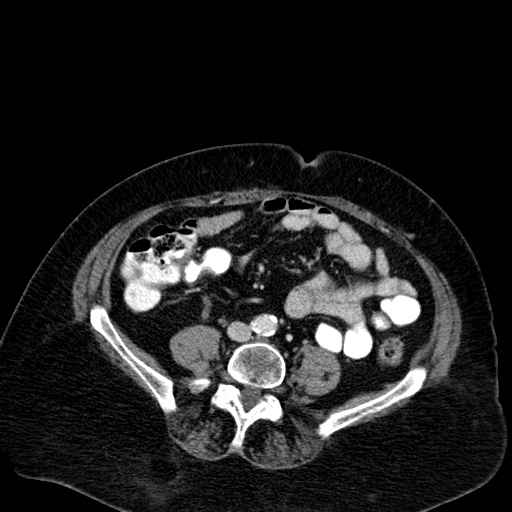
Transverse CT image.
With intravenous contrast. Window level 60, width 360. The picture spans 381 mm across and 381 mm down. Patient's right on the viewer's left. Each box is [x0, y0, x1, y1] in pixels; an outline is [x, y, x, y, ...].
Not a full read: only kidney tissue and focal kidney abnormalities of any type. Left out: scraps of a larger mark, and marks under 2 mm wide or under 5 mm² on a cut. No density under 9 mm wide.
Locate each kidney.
This slice is roughly 3 cm below the level of the kidneys and shows no kidney.
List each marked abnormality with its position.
None.